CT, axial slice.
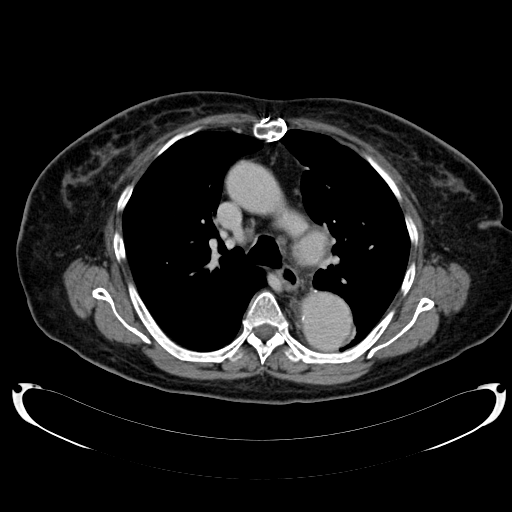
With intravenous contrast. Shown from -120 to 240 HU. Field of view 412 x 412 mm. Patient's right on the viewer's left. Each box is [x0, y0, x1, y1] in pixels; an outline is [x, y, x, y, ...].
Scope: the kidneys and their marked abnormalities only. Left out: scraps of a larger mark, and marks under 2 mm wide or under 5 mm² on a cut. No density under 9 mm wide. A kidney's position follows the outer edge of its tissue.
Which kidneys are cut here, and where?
The slice lies above the level of the kidneys, by about 17 cm; no kidney tissue is cut.
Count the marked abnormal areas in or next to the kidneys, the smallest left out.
None.